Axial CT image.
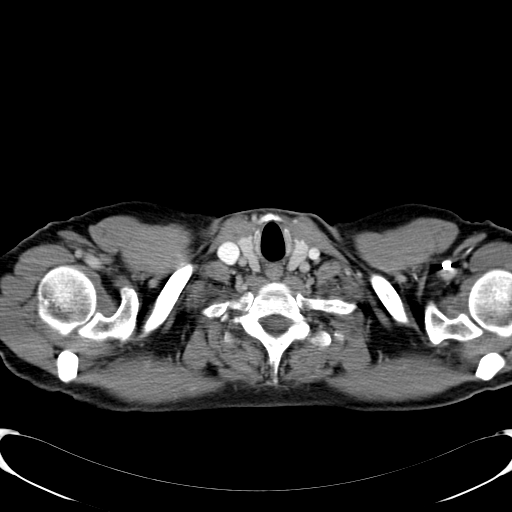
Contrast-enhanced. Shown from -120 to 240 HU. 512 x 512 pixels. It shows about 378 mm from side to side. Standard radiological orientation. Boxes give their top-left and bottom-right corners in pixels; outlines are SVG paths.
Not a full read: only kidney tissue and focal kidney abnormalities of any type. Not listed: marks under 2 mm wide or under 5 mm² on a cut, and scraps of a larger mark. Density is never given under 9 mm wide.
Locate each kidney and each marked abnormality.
No kidney is on this slice, which lies about 30 cm above the level of the kidney.